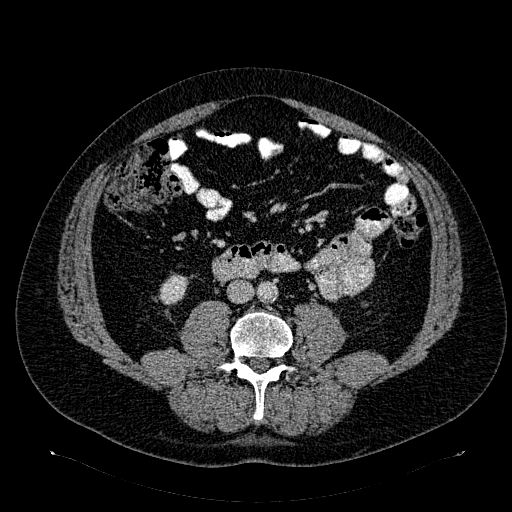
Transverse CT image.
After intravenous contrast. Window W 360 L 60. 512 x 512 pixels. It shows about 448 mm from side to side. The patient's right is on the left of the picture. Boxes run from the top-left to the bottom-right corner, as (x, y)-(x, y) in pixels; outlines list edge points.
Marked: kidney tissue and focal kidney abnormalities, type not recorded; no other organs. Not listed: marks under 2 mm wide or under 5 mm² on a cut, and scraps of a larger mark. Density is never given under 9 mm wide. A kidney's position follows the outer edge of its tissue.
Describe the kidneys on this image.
Right kidney tissue: (159, 272)-(188, 305), cut through its lower pole. No left kidney on this image.
- Right renal focal abnormality, at (170, 292)-(176, 297); smaller than 5 mm in this plane.